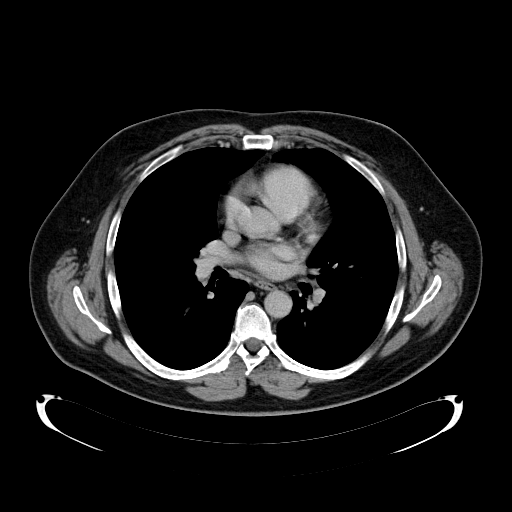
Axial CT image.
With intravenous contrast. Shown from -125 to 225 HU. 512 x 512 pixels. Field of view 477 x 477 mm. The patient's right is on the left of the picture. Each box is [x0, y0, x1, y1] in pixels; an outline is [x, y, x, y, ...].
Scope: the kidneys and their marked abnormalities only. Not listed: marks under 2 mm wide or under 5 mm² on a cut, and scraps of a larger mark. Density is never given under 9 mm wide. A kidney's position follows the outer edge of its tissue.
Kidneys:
No kidney is on this slice, which lies about 14 cm above the level of the kidneys.